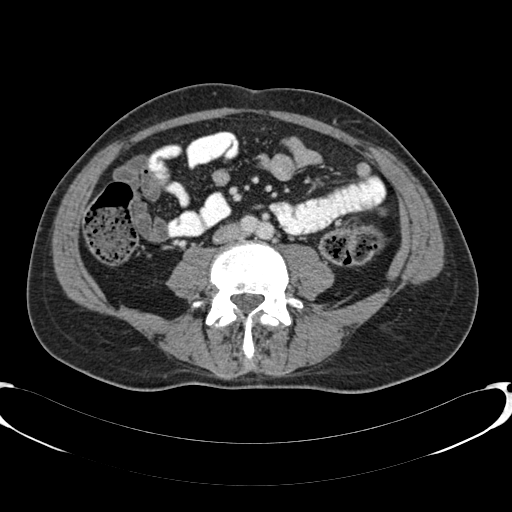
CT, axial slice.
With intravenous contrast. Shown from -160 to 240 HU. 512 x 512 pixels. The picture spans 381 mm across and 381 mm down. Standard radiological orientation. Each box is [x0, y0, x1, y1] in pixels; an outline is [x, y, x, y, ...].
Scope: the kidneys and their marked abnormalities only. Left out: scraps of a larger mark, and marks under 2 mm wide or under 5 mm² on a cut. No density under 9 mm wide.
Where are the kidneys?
This slice is less than 3 cm below the level of the kidneys and shows no kidney.
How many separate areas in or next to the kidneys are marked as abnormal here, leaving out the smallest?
None.